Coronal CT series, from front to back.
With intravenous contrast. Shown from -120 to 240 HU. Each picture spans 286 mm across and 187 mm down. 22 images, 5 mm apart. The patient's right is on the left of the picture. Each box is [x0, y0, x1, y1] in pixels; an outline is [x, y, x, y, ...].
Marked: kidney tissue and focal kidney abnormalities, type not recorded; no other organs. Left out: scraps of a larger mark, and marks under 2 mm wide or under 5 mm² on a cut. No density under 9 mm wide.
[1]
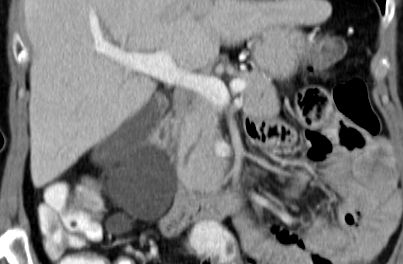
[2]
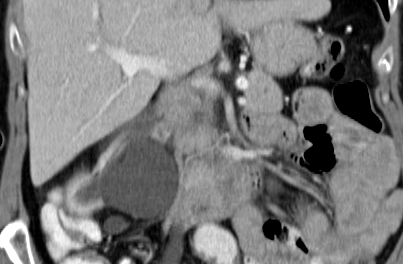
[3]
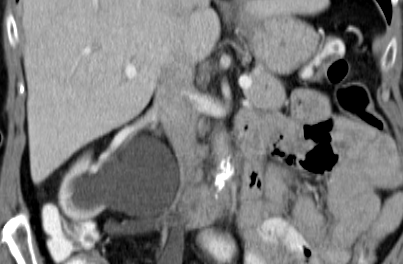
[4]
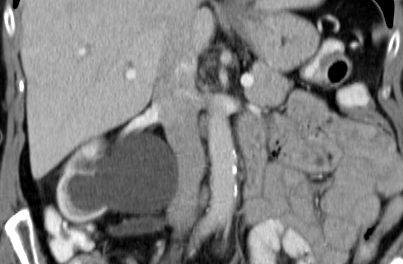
The right kidney comes into view on image 2. Image 4: right kidney [55, 137, 108, 224]. No abnormality is marked on images 1 to 4.
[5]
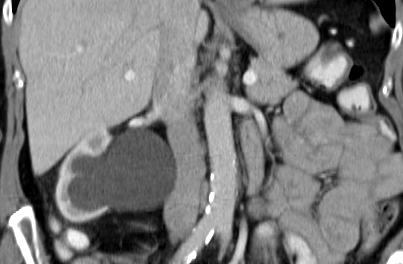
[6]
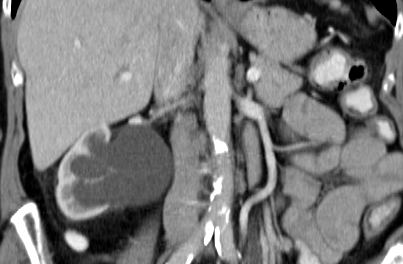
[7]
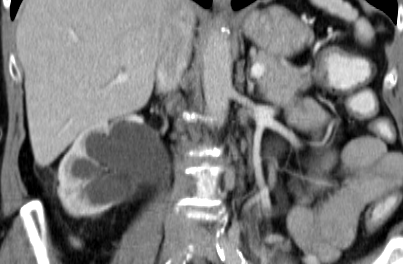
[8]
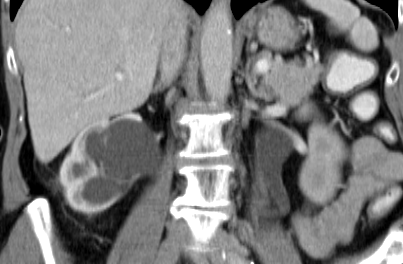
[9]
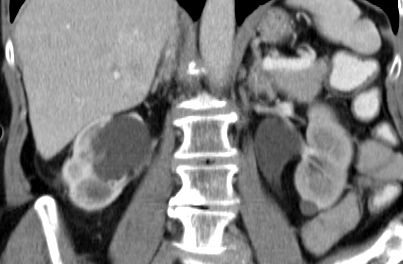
The left kidney comes into view on image 7. Image 5: right kidney [54, 128, 113, 224]. An abnormality on the left continues beyond image 9.
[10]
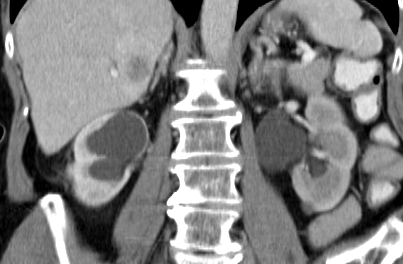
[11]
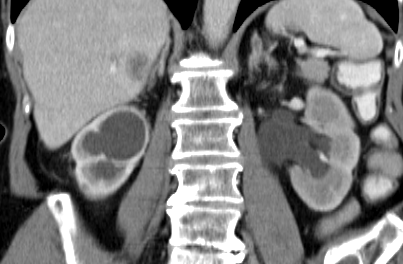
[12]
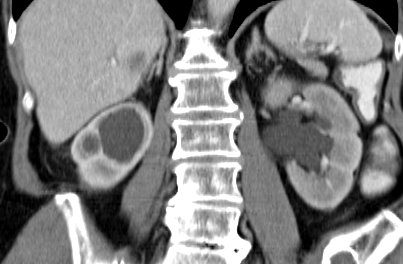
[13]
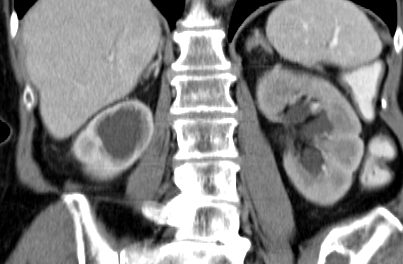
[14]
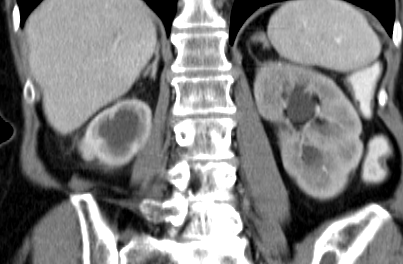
On image 10, right kidney [69, 110, 135, 208] and left kidney outline [317, 95, 324, 95, 336, 104, 343, 113, 346, 123, 353, 132, 357, 141, 357, 155, 351, 172, 352, 178, 347, 192, 333, 209, 322, 214, 315, 213, 313, 208, 308, 203, 303, 202, 300, 199, 295, 191, 292, 182, 293, 169, 299, 163, 305, 163, 310, 174, 316, 177, 319, 176, 326, 167, 327, 160, 320, 153, 321, 149, 315, 144, 310, 136, 310, 124, 306, 119, 305, 115, 308, 102]. 1.4 x 1.2 cm abnormality of the left kidney, lower third, seen from image 8 to 10; on image 9 it is at [299, 198, 320, 217]; average density 25 HU, hypodense to the adjacent parenchyma (110 HU). The right kidney has an abnormality of 1.0 x 0.5 cm, seen from image 11 to 12; on image 12 it is at [79, 179, 92, 193].
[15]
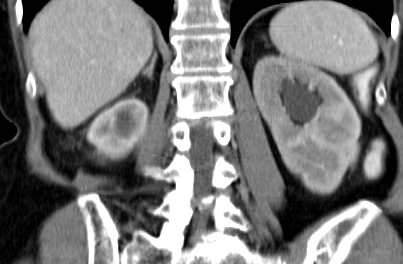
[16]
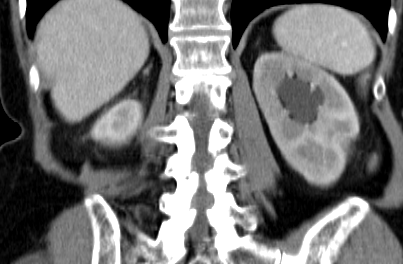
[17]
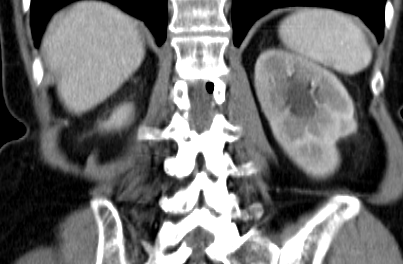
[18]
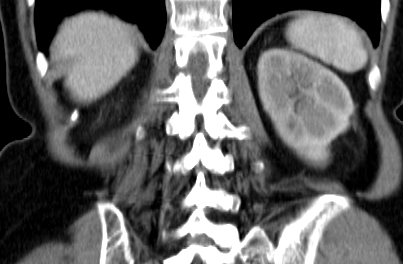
Image 16: right kidney [92, 97, 144, 148] and left kidney [250, 50, 362, 189]. Images 15 to 18: no abnormality recorded. Right kidney: last seen on image 17.
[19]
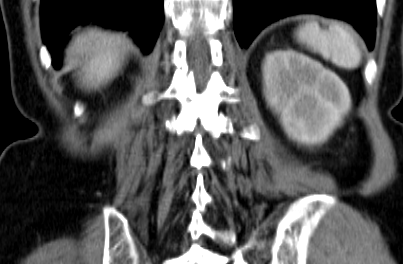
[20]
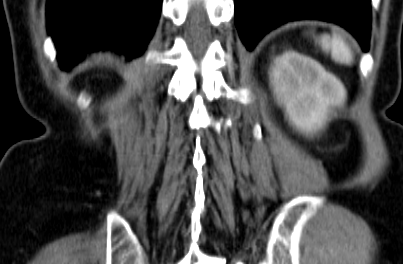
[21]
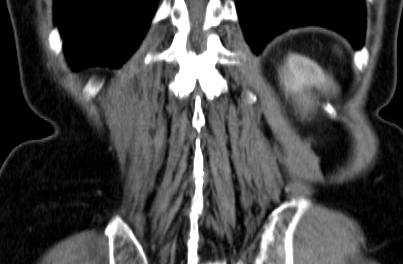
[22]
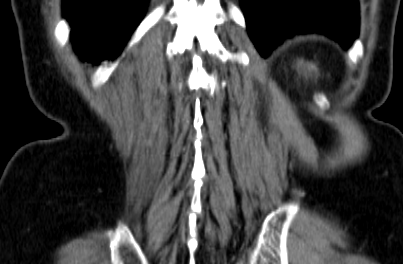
On image 22, left kidney [296, 60, 317, 76]. No abnormality is marked on images 19 to 22. Left kidney: last seen on image 22.
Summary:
The right kidney has about 80 mL of tissue and one marked abnormality.
Left kidney: about 13 cm long, about 200 mL of kidney tissue, one marked abnormality seen on these images.